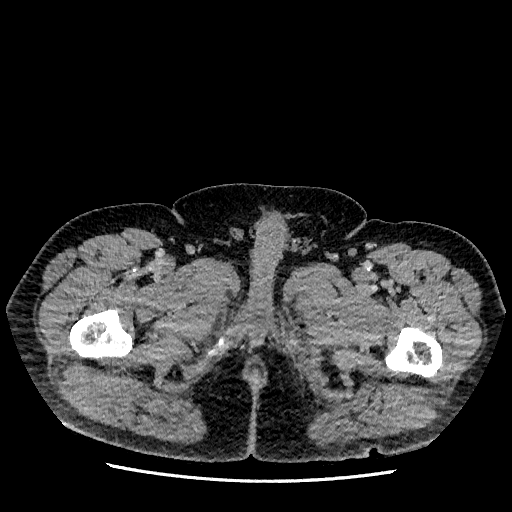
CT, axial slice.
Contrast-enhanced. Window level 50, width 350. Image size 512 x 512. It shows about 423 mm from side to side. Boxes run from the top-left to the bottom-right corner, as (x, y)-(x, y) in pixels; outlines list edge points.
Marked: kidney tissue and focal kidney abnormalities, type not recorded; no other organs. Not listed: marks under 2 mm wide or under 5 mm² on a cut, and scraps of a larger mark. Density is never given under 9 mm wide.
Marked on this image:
This slice is about 21 cm below the level of the kidneys and shows no kidney.